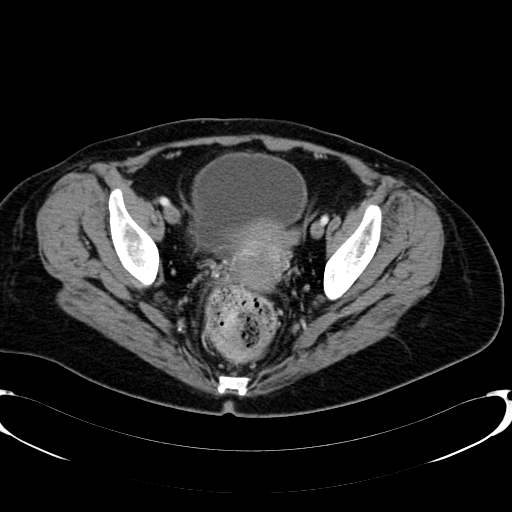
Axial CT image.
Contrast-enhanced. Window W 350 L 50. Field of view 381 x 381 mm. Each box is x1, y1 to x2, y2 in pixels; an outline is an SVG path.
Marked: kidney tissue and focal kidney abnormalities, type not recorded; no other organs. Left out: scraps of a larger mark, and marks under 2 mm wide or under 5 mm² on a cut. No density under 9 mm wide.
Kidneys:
This slice is roughly 12 cm below the level of the kidneys and shows no kidney.